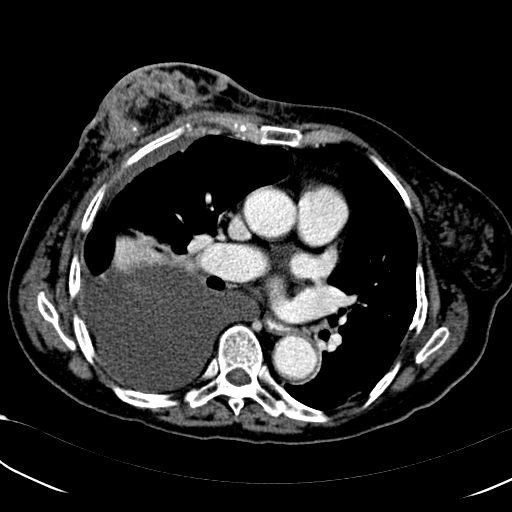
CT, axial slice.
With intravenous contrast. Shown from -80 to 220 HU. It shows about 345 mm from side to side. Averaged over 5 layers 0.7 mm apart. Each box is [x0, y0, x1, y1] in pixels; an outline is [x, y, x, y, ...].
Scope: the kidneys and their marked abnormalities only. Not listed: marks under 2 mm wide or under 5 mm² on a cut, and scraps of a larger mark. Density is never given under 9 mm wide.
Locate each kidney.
This slice is about 12 cm above the level of the kidney and shows no kidney.
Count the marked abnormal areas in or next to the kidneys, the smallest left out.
None.